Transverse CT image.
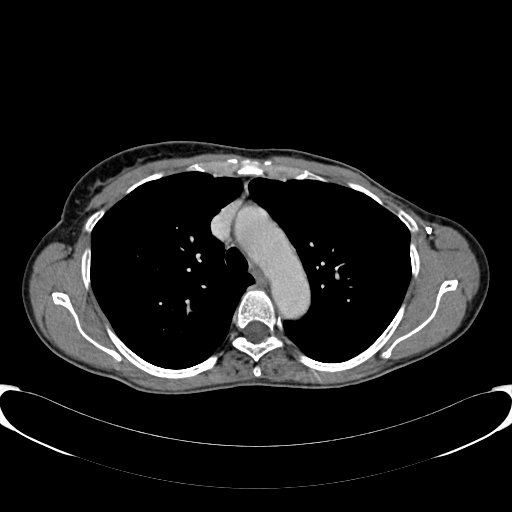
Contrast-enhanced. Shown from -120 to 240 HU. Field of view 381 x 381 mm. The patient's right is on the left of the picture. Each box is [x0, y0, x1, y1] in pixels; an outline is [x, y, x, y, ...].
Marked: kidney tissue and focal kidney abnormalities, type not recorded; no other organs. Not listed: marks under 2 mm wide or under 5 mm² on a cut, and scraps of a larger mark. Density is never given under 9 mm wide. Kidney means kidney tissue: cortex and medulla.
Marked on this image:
No kidney is on this slice, which lies roughly 17 cm above the level of the kidneys.